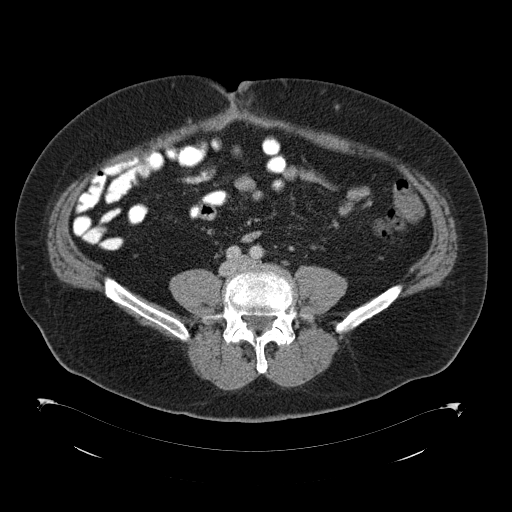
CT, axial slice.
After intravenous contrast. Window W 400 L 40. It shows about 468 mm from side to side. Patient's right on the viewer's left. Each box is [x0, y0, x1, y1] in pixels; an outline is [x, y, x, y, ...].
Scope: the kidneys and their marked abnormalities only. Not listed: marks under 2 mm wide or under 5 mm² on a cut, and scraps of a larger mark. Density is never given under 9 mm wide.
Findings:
No kidney is on this slice, which lies about 6 cm below the level of the kidneys.